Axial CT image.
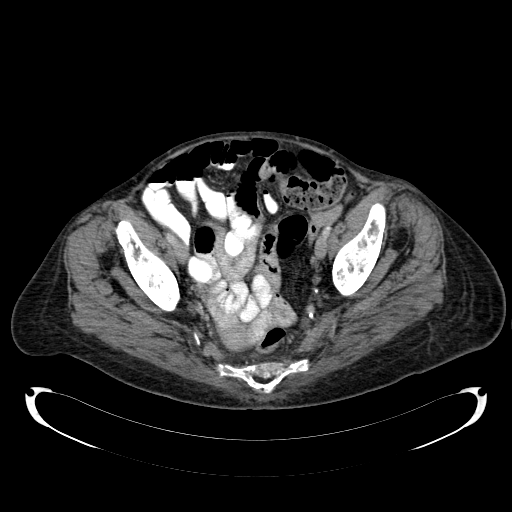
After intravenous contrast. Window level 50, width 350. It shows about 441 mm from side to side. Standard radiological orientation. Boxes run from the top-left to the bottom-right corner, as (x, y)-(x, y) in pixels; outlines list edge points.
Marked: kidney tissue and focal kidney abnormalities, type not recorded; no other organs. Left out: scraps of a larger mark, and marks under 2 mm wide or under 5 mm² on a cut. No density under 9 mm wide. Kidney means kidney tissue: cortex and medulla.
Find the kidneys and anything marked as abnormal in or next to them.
No kidney is on this slice, which lies roughly 7 cm below the level of the kidneys.